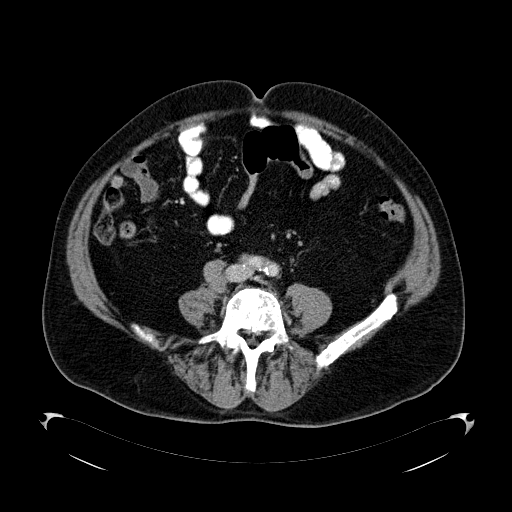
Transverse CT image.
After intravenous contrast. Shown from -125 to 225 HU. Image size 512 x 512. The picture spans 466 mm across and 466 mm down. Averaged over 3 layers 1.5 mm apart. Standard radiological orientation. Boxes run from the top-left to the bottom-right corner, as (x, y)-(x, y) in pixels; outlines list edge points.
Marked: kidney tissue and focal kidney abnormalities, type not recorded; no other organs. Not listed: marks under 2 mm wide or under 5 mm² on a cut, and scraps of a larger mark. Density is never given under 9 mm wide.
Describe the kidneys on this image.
No kidney is on this slice, which lies roughly 5 cm below the level of the kidneys.